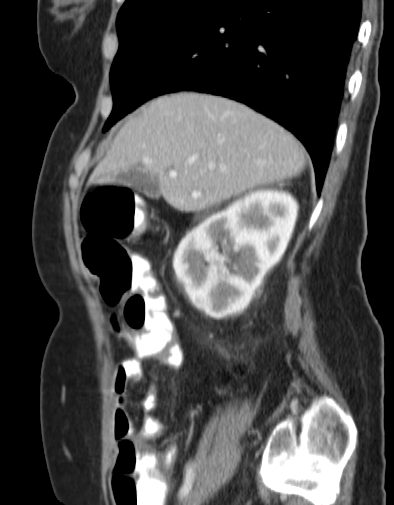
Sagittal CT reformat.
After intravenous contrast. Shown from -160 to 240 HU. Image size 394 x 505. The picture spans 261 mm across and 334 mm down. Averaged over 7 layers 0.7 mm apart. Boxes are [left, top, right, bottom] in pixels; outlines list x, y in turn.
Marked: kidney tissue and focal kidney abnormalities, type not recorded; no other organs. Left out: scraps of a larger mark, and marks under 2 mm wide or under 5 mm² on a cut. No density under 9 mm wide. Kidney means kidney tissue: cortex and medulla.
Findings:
Right kidney tissue: outline [263, 190, 278, 190, 291, 196, 296, 200, 298, 210, 294, 231, 291, 235, 284, 254, 266, 275, 249, 306, 231, 319, 212, 319, 200, 312, 188, 300, 183, 292, 177, 279, 176, 269, 174, 267, 175, 253, 183, 239, 193, 229, 214, 213, 221, 208, 244, 198, 252, 192].